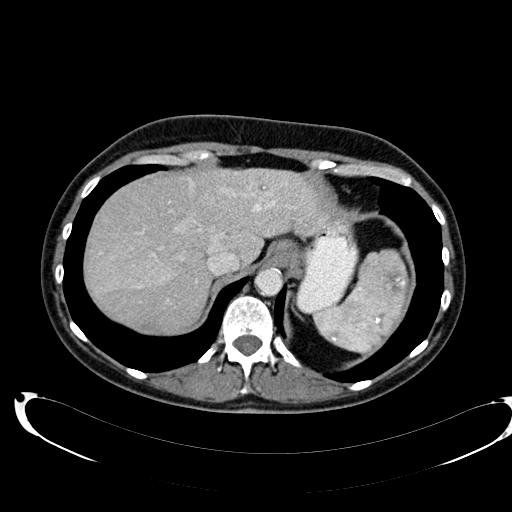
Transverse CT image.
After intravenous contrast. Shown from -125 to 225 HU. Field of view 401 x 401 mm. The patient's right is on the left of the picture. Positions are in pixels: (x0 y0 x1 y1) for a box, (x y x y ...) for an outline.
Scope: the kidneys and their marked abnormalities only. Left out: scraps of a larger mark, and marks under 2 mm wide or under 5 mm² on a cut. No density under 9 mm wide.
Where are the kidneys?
No kidney is on this slice, which lies about 3 cm above the level of the kidneys.
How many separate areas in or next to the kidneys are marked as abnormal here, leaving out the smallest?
None.